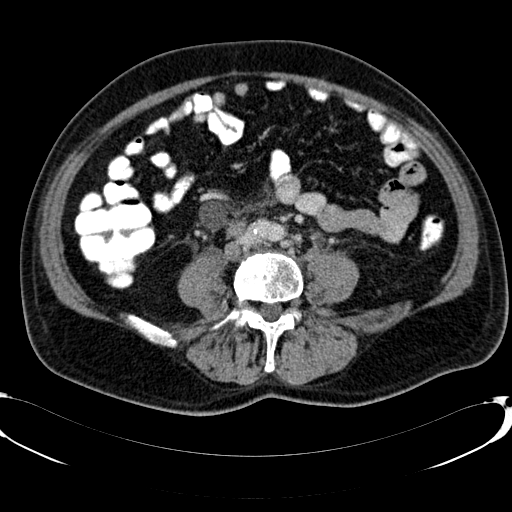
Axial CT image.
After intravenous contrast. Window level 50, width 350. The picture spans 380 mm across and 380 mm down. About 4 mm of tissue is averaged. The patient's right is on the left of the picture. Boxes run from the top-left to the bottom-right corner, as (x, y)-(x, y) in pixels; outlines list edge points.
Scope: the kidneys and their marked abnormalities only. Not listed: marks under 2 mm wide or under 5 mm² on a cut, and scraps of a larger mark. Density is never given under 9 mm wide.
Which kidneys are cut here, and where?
The slice lies below the level of the kidneys, by less than 3 cm; no kidney tissue is cut.
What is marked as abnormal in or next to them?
None.